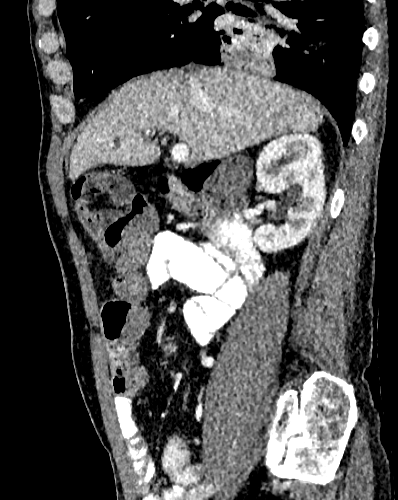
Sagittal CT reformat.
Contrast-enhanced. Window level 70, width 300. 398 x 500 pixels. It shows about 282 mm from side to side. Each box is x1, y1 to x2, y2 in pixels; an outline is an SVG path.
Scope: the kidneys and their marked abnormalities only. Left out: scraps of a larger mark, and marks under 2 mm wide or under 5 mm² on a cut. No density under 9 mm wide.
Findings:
Right kidney tissue: outline M291 134H308L316 138L320 143L324 169V202L322 205L319 219L309 234L297 246L284 249L275 254L265 253L259 249V247L256 244L254 240L255 232L265 223L273 226H281L287 219L288 212L296 200V195L300 188L296 183H290L283 187H278L272 192L267 191L263 187H259L257 176V162L259 154L269 142L276 140L279 137Z.
No focal abnormality is marked in the right kidney on this image.